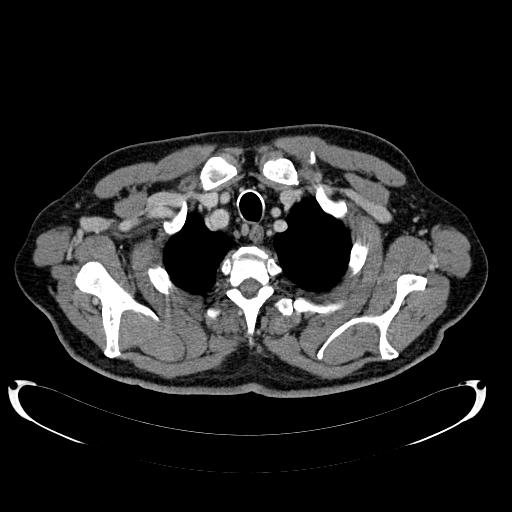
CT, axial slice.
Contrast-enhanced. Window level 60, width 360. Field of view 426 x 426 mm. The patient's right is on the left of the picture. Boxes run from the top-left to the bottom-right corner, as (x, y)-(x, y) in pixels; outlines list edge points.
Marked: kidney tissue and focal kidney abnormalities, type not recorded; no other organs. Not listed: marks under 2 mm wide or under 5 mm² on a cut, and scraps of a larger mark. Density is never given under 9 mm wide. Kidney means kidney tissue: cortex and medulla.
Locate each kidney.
The slice lies above the level of the kidneys, by roughly 25 cm; no kidney tissue is cut.
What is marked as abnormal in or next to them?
None.